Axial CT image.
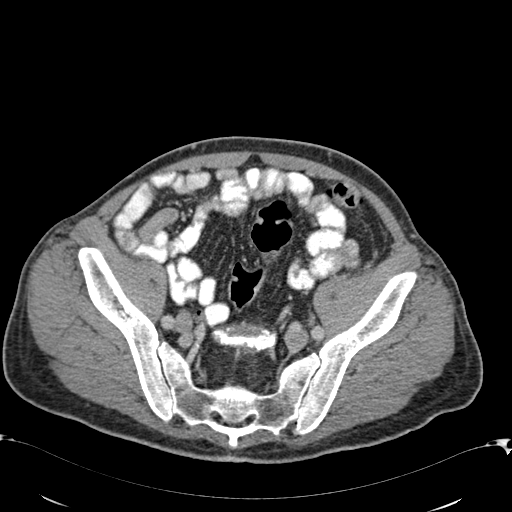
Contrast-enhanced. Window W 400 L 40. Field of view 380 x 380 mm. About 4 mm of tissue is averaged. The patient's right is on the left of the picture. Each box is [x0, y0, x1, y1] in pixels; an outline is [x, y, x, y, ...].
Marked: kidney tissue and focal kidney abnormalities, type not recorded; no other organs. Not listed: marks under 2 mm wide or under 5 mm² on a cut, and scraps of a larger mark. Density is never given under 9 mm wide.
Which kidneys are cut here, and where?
The slice lies below the level of the kidneys, by about 3 cm; no kidney tissue is cut.
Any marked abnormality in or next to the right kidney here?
No.
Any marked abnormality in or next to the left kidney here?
No.